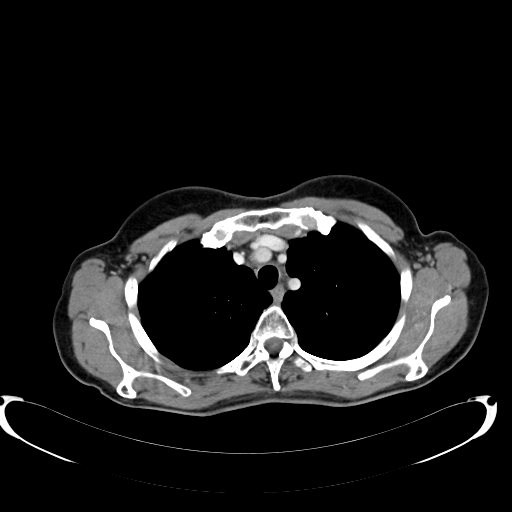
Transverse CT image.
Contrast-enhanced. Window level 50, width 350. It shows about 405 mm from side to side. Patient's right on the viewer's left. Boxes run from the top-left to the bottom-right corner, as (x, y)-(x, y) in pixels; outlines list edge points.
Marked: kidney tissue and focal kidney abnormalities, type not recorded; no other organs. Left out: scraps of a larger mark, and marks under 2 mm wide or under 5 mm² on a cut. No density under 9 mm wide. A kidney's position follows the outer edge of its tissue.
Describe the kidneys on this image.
The slice lies above the level of the kidney, by roughly 22 cm; no kidney tissue is cut.